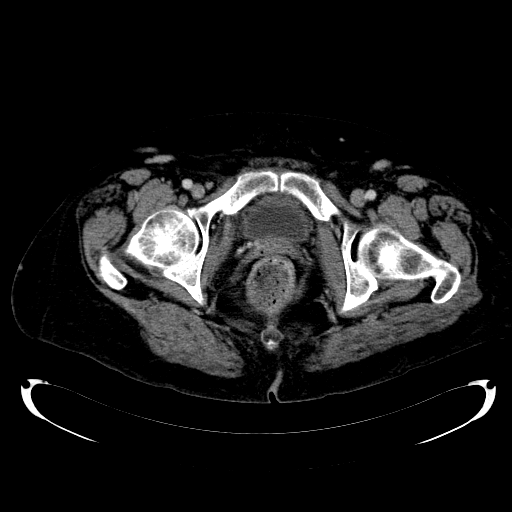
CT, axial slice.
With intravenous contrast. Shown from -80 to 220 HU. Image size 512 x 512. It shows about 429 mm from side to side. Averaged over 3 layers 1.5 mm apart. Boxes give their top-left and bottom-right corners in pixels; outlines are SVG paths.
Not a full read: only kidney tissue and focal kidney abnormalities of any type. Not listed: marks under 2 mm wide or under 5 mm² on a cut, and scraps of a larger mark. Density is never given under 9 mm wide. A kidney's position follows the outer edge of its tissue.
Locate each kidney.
The slice lies below the level of the kidney, by about 18 cm; no kidney tissue is cut.
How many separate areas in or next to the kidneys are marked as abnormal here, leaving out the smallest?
None.